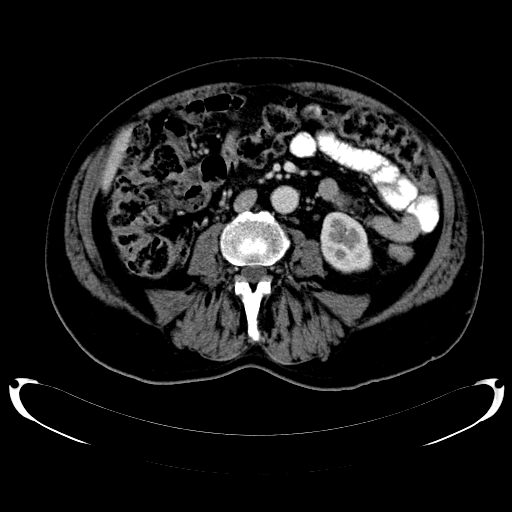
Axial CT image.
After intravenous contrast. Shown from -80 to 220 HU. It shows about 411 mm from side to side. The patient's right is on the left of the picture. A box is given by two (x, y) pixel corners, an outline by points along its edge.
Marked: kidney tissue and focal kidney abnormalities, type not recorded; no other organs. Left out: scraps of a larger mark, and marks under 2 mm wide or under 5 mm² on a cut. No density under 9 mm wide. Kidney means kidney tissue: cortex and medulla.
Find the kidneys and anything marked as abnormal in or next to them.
No right kidney on this image. The left renal parenchyma is at (319, 210)-(374, 273), at the level of its lower pole.
No lesion is recorded in the left kidney on this cut.